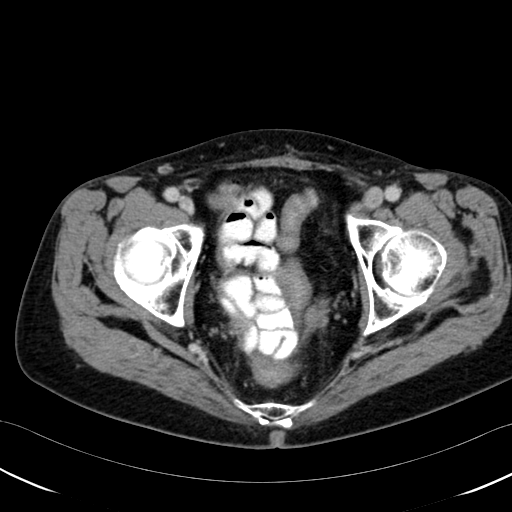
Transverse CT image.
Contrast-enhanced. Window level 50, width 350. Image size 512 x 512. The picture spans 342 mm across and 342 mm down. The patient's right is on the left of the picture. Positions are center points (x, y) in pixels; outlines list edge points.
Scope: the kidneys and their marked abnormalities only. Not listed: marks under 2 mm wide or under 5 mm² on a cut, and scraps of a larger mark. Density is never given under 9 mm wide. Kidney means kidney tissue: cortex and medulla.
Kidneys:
The slice lies below the level of the kidneys, by about 12 cm; no kidney tissue is cut.